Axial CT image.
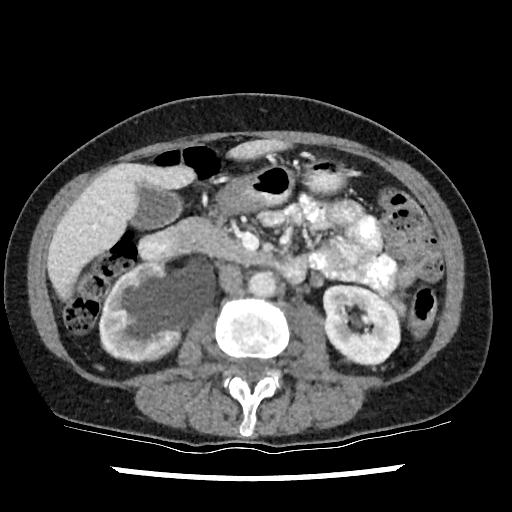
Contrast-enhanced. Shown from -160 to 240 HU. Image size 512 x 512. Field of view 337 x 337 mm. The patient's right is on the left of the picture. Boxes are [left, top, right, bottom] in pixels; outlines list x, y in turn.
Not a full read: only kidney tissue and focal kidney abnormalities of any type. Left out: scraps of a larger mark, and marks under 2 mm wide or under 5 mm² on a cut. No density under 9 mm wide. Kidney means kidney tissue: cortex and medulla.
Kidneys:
Right kidney tissue: [98, 262, 183, 364]. Left kidney tissue: [321, 284, 403, 368].
No focal abnormality is marked in either kidney on this image.